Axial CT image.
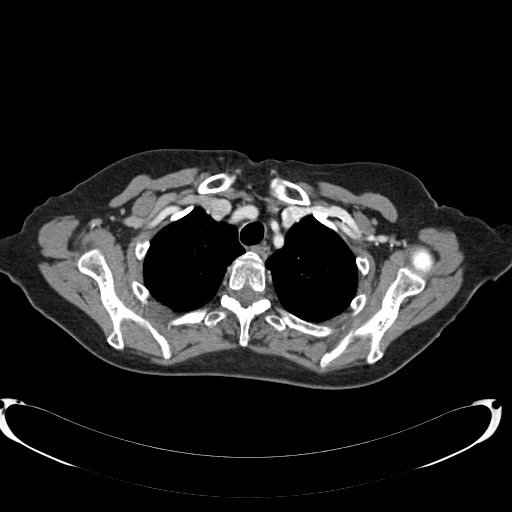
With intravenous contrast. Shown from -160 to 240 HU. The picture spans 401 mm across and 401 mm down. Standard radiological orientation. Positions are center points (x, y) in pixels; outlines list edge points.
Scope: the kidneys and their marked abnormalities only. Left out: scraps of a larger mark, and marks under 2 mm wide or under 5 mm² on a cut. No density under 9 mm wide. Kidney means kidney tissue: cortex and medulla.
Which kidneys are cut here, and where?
No kidney is on this slice, which lies about 20 cm above the level of the kidneys.
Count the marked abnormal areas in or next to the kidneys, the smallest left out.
None.